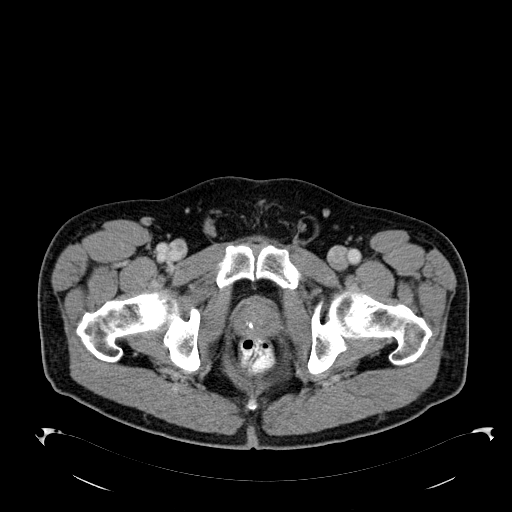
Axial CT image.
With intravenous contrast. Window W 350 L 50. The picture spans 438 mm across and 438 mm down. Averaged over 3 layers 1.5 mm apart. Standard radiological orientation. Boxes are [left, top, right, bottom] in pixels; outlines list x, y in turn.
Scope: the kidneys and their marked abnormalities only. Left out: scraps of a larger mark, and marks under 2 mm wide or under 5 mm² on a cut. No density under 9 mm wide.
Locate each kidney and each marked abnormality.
The slice lies below the level of the kidneys, by about 18 cm; no kidney tissue is cut.